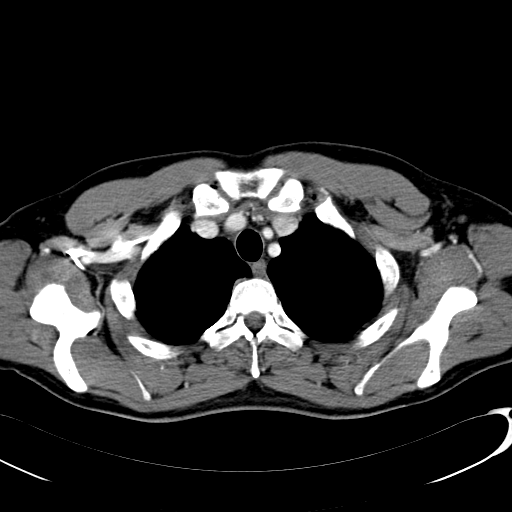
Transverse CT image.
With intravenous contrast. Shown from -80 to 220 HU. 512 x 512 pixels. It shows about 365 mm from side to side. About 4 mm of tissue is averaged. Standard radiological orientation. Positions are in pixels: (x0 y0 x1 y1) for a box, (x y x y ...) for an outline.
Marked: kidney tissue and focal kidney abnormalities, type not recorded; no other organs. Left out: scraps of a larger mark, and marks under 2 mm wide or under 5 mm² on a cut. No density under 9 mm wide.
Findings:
The slice lies above the level of the kidneys, by roughly 25 cm; no kidney tissue is cut.